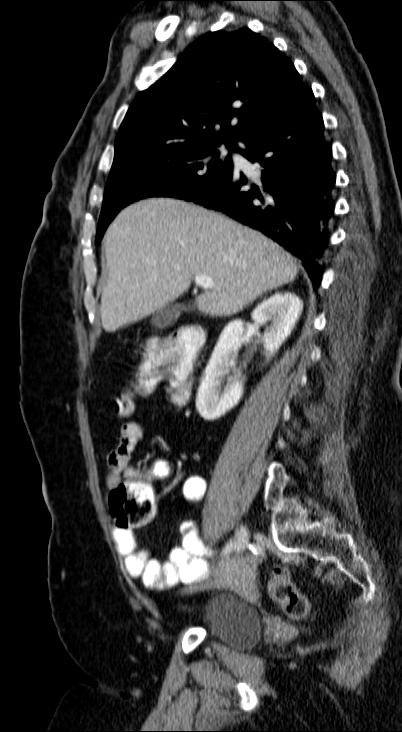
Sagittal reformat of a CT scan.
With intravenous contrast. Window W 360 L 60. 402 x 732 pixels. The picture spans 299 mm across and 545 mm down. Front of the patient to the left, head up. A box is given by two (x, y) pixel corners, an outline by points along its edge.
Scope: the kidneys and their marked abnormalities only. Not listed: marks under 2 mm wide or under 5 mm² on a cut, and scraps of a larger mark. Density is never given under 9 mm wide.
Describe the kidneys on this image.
Right kidney tissue: in two parts, outline (232, 321) (242, 321) (244, 323) (244, 329) (241, 337) (241, 346) (235, 350) (232, 357) (232, 358) (234, 359) (234, 368) (240, 370) (243, 378) (242, 395) (238, 403) (225, 415) (219, 419) (208, 421) (203, 419) (199, 414) (196, 407) (196, 397) (206, 367) (213, 355) (219, 338) (223, 330) and outline (277, 292) (290, 292) (293, 294) (297, 294) (302, 301) (302, 310) (299, 319) (288, 338) (277, 352) (270, 356) (266, 352) (264, 346) (264, 335) (267, 327) (265, 325) (257, 325) (253, 320) (253, 313) (259, 304) (261, 304) (264, 300) (273, 296).
No focal abnormality is marked in the right kidney on this image.